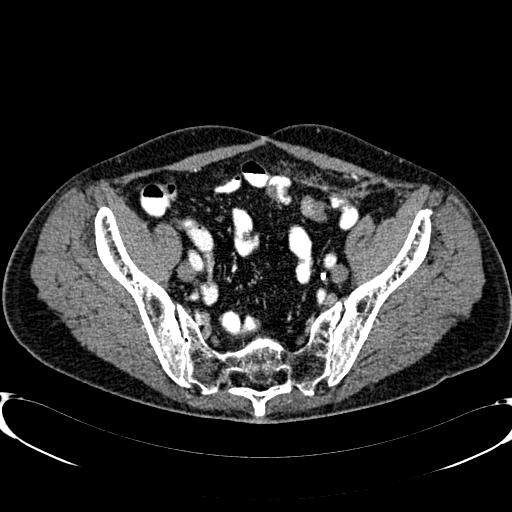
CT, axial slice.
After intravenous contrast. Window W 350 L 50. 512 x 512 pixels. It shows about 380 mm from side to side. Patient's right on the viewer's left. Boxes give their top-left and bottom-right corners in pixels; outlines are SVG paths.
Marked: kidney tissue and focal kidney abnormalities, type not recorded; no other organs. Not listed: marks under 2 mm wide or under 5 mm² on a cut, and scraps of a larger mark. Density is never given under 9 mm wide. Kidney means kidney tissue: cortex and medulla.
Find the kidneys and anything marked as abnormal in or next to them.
No kidney is on this slice, which lies about 12 cm below the level of the kidneys.